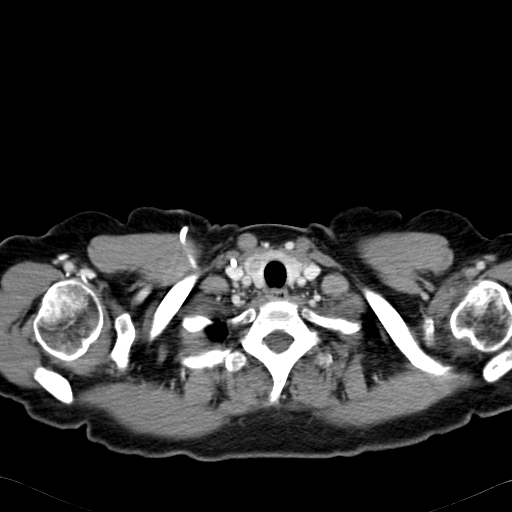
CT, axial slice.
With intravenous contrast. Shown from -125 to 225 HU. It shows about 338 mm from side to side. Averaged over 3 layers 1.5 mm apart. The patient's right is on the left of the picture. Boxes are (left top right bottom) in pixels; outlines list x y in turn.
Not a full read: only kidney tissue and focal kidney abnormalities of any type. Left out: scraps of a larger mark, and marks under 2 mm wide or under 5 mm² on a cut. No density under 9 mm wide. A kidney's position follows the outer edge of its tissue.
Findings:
No kidney is on this slice, which lies roughly 23 cm above the level of the kidneys.